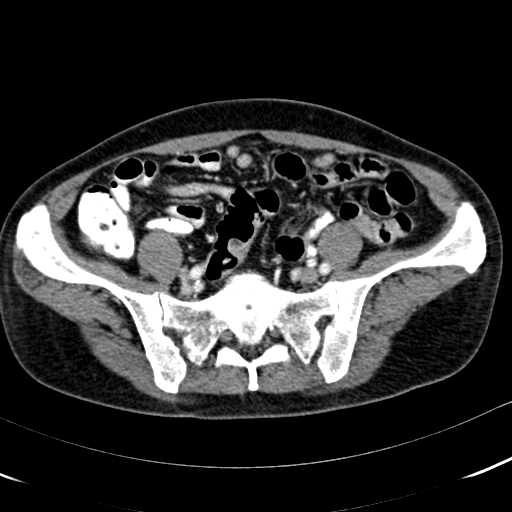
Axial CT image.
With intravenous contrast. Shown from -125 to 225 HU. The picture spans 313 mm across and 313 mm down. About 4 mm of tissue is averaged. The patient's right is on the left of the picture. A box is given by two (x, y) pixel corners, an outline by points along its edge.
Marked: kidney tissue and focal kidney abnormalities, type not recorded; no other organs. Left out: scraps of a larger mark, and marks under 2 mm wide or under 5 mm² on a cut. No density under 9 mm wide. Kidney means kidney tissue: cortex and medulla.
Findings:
No kidney is on this slice, which lies about 8 cm below the level of the kidneys.